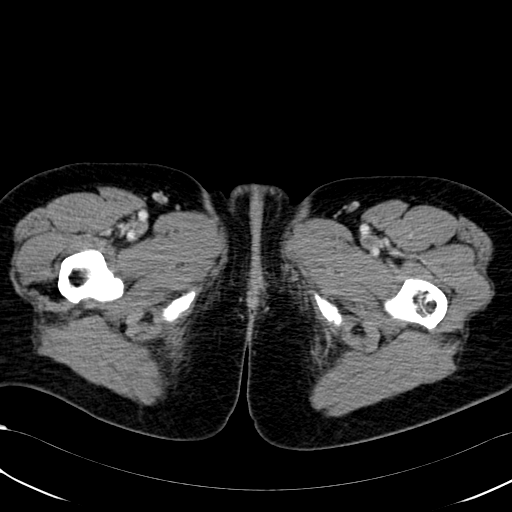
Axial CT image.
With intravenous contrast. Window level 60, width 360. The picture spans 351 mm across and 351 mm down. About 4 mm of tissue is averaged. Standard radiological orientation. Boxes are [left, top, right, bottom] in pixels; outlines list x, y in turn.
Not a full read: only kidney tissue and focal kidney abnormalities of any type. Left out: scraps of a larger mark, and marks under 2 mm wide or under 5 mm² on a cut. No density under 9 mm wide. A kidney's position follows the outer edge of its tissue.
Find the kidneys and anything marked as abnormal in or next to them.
The slice lies below the level of the kidneys, by roughly 24 cm; no kidney tissue is cut.